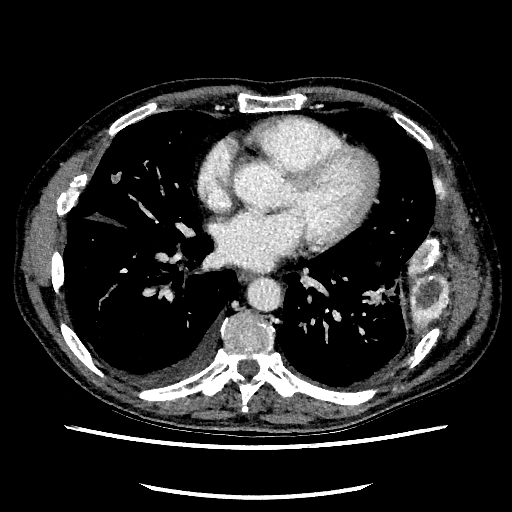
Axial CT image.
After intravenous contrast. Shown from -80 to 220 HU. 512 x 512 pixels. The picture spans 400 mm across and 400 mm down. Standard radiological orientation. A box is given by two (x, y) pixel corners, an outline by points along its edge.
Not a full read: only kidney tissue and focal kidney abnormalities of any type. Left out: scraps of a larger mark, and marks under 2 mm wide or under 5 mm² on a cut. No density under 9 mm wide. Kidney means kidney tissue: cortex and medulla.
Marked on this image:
The slice lies above the level of the kidneys, by about 9 cm; no kidney tissue is cut.